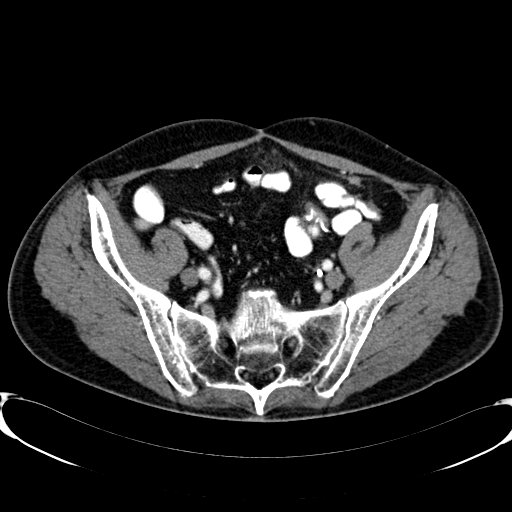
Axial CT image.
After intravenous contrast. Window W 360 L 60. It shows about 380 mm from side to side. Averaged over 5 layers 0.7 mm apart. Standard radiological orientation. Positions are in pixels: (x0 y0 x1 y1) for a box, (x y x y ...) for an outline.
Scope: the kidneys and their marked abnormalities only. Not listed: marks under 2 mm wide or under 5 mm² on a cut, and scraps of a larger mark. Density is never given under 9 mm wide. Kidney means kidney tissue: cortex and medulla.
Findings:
This slice is roughly 12 cm below the level of the kidneys and shows no kidney.